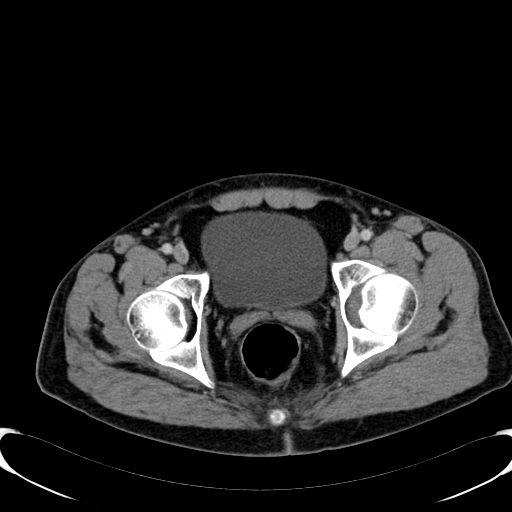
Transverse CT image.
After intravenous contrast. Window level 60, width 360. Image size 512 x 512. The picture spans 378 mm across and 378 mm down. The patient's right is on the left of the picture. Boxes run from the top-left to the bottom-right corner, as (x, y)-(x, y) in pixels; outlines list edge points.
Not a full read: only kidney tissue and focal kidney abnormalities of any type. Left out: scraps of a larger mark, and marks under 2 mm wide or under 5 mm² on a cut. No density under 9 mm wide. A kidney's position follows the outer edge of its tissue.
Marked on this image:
The slice lies below the level of the kidney, by roughly 14 cm; no kidney tissue is cut.